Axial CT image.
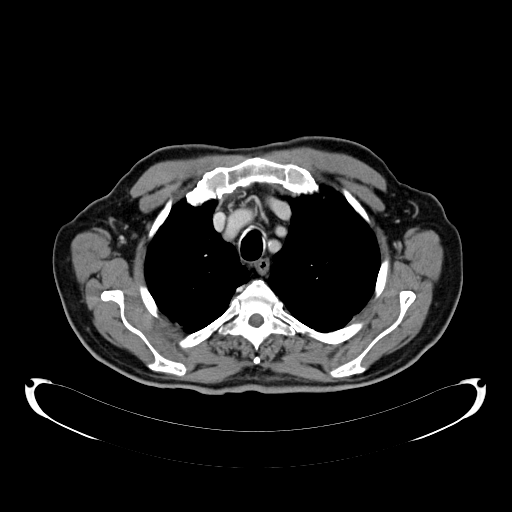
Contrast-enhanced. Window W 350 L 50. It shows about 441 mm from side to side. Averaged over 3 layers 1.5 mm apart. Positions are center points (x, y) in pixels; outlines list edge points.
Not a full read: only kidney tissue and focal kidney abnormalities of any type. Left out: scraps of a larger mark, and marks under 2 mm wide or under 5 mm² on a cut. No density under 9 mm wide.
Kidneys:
This slice is about 23 cm above the level of the kidneys and shows no kidney.